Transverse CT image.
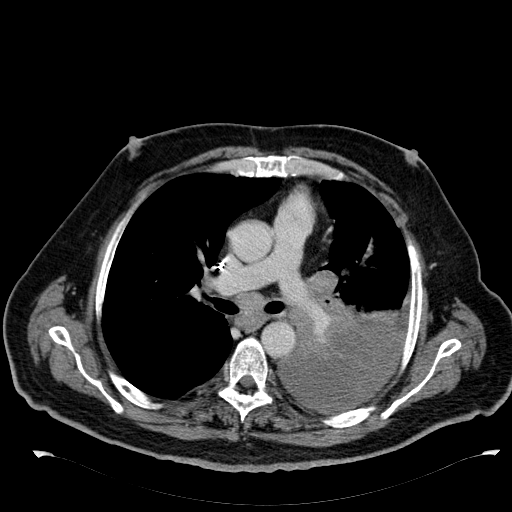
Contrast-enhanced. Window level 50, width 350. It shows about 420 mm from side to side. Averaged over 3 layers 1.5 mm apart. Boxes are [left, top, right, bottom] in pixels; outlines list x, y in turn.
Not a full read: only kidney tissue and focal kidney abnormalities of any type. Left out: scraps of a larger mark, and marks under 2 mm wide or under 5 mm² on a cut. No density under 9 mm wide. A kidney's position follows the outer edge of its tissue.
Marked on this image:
No kidney is on this slice, which lies roughly 17 cm above the level of the kidneys.